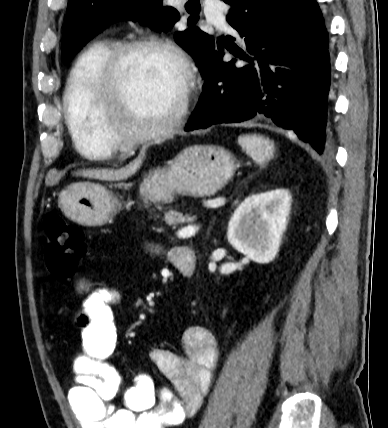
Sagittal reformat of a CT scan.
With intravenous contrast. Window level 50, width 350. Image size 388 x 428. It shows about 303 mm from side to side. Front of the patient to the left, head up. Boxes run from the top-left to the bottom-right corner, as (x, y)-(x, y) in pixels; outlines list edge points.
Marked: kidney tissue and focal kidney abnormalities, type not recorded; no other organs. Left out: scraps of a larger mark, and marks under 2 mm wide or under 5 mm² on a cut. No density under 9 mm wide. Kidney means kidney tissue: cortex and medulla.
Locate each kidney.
The left renal parenchyma is at (225, 186)-(294, 266).
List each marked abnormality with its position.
The left kidney shows no marked abnormality here.